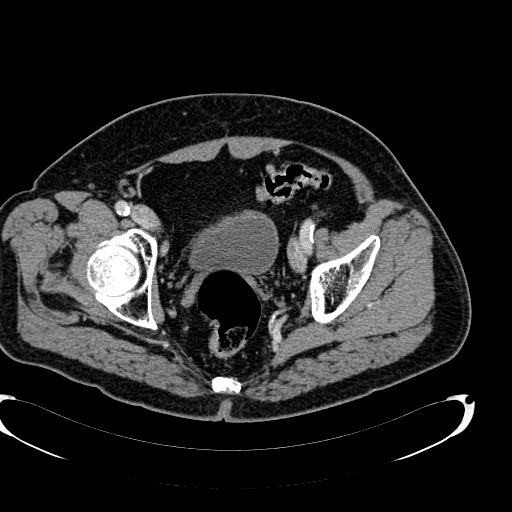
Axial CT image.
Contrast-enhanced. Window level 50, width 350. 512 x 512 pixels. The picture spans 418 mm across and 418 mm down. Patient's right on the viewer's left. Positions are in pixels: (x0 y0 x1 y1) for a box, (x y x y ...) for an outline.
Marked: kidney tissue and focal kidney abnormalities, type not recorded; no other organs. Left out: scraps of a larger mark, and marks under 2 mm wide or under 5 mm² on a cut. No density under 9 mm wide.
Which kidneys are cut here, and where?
The slice lies below the level of the kidneys, by roughly 12 cm; no kidney tissue is cut.
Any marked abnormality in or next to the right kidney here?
No.
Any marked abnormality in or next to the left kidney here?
No.